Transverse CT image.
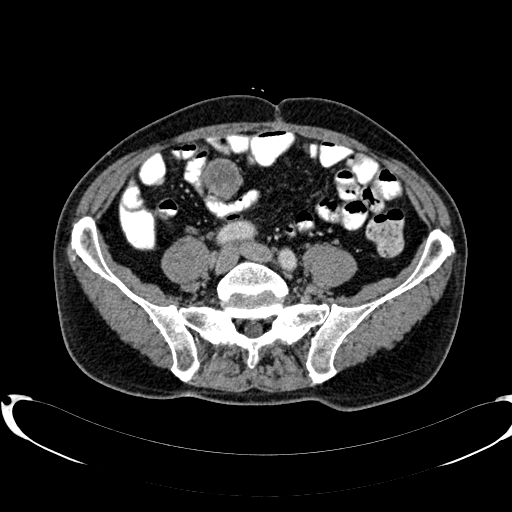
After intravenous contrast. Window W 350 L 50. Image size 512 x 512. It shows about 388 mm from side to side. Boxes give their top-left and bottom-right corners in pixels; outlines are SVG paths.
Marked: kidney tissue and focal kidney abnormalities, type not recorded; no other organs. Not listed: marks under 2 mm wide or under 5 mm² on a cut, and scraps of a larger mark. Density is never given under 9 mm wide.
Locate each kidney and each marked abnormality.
The slice lies below the level of the kidneys, by roughly 4 cm; no kidney tissue is cut.